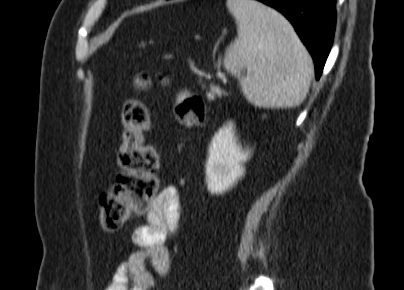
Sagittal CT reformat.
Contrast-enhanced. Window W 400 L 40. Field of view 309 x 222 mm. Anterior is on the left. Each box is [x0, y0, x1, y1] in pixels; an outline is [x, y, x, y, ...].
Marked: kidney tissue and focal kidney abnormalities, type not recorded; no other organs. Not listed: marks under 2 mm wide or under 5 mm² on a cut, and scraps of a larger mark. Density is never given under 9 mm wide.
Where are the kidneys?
Left kidney tissue: outline [228, 123, 232, 123, 235, 126, 234, 128, 236, 130, 237, 141, 242, 147, 247, 149, 249, 155, 245, 161, 245, 169, 240, 179, 226, 192, 211, 192, 207, 188, 208, 184, 205, 169, 205, 164, 208, 160, 209, 146, 216, 132].
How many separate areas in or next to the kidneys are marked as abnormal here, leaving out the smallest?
None.
No focal abnormality is marked in the left kidney on this image.